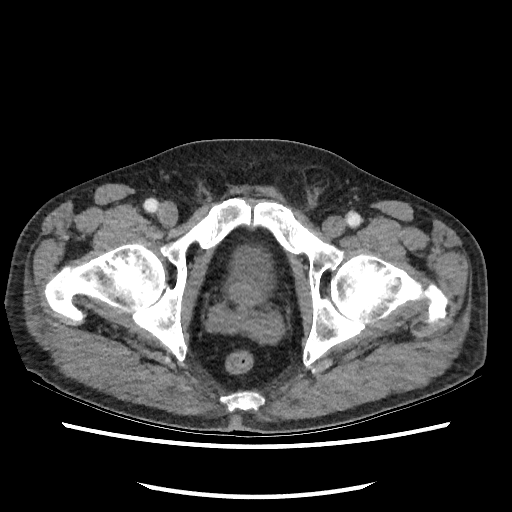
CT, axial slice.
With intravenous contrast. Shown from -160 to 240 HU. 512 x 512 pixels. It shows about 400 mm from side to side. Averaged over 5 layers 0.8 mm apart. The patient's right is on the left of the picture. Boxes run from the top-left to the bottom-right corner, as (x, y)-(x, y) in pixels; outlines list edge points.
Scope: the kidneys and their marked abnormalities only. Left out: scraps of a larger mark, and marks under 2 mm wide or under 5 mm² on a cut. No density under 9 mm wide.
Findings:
No kidney is on this slice, which lies about 19 cm below the level of the kidneys.